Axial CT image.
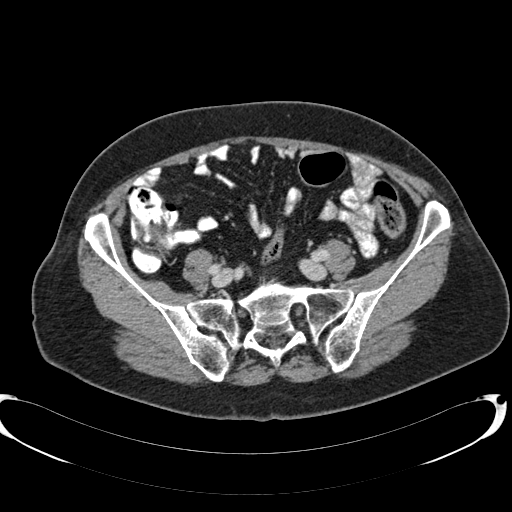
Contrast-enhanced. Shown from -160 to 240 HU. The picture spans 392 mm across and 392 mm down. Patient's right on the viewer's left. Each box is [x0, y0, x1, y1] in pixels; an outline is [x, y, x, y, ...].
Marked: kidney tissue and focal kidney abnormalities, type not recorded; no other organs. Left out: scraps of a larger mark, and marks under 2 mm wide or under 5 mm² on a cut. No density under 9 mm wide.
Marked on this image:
No kidney is on this slice, which lies about 6 cm below the level of the kidneys.